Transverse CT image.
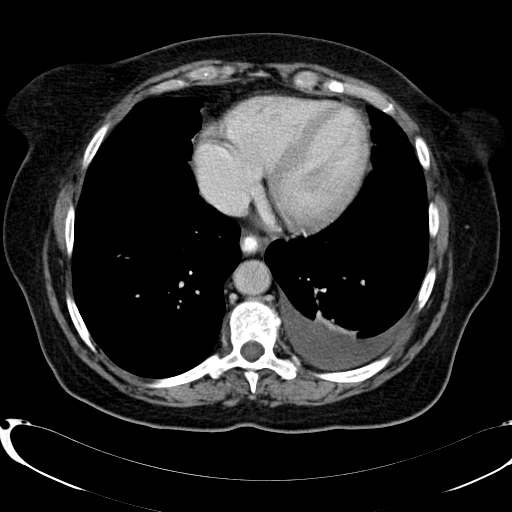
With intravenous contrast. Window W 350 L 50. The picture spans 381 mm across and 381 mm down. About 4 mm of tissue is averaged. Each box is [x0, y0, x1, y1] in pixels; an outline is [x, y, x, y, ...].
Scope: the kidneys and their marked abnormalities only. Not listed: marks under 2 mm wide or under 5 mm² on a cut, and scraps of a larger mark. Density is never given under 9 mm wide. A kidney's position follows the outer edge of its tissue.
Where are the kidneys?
No kidney is on this slice, which lies about 6 cm above the level of the kidneys.
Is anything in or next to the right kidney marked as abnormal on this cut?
No.
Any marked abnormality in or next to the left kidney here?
No.